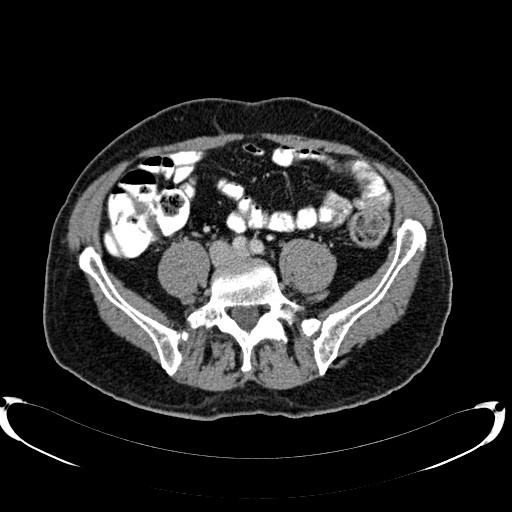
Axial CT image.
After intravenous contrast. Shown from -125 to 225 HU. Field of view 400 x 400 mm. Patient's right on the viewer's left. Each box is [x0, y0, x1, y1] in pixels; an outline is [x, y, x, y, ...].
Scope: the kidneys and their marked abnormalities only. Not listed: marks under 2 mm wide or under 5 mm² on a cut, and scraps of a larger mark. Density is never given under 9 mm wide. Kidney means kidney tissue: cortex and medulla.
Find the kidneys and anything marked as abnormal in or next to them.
No kidney is on this slice, which lies roughly 5 cm below the level of the kidneys.